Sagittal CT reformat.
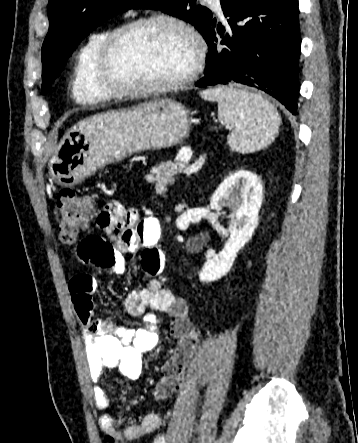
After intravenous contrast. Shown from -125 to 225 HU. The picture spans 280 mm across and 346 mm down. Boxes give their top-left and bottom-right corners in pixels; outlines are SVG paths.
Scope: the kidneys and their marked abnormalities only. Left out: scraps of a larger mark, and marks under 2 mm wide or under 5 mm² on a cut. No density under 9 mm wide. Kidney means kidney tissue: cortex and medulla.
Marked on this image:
The left renal parenchyma is at x1=197 y1=167 x2=265 y2=285.
No focal abnormality is marked in the left kidney on this image.